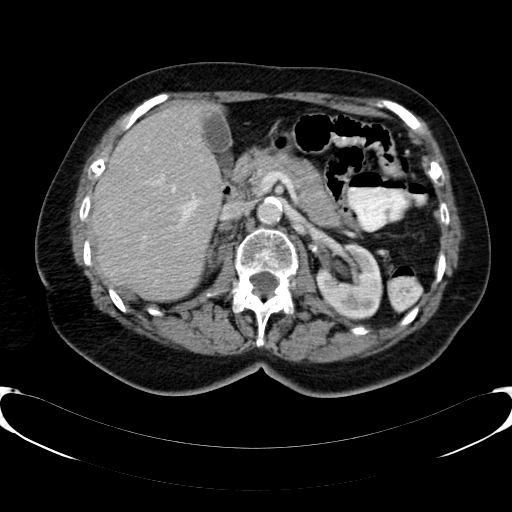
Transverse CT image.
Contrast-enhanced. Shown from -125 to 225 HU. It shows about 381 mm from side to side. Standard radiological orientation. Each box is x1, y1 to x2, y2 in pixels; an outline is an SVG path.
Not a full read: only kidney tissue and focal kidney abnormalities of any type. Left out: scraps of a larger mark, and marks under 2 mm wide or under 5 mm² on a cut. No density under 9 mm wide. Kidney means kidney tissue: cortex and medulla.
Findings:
The right kidney is not seen on this cut. Left kidney x1=315 y1=243 x2=385 y2=320; the slice crosses its middle third.
No focal abnormality is recorded in the left kidney on this cut.